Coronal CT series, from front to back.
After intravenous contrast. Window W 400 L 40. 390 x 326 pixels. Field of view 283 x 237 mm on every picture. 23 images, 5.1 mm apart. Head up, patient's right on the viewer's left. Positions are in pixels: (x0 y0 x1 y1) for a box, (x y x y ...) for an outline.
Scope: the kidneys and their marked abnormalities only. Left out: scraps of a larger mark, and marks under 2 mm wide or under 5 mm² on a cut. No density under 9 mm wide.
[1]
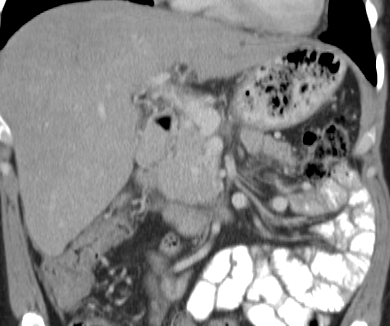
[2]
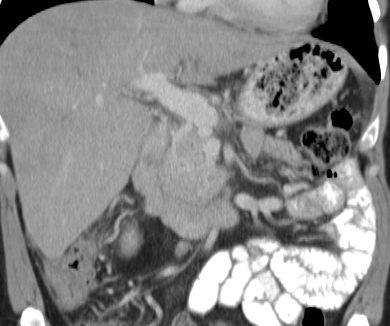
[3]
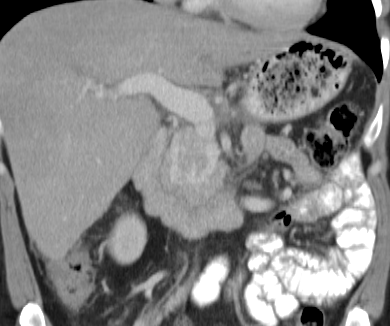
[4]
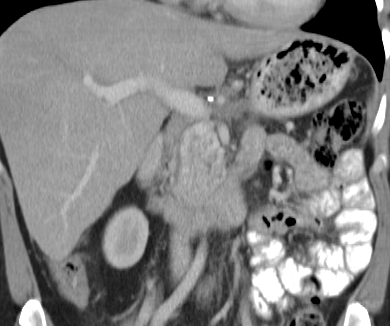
The right kidney comes into view on image 2. On image 3, right kidney (107 214 149 267). No lesion is marked on images 1 to 4.
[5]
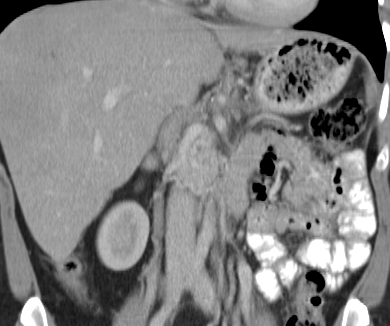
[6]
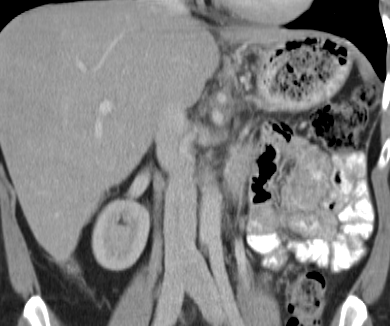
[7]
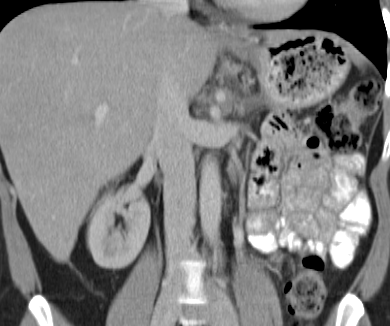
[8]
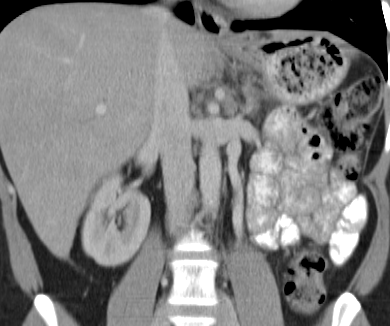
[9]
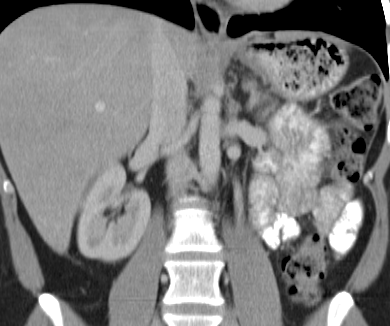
On image 9, right kidney (74 163 153 265). No lesion is marked on images 5 to 9.
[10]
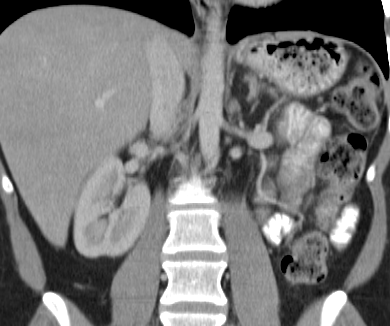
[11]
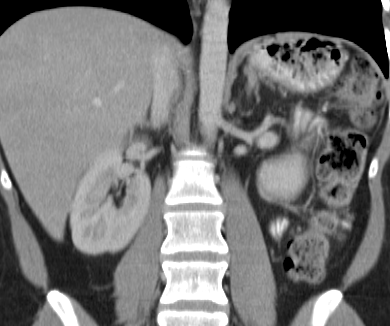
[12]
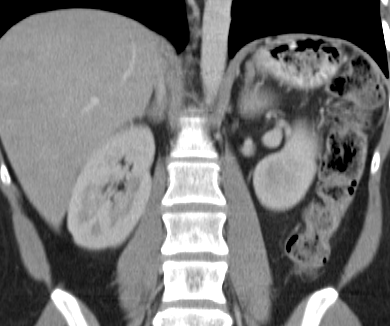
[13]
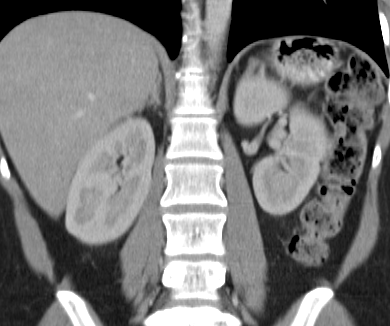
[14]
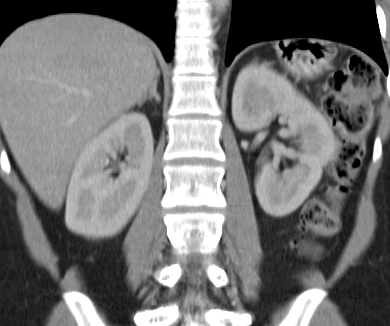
Left kidney: first seen on image 11. Image 12: right kidney (65 123 157 253). No lesion is marked on images 10 to 14.
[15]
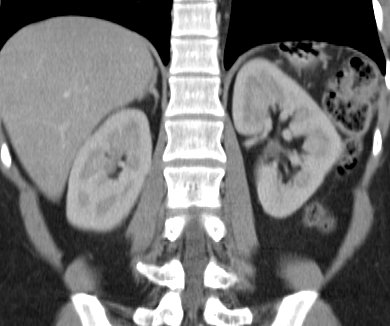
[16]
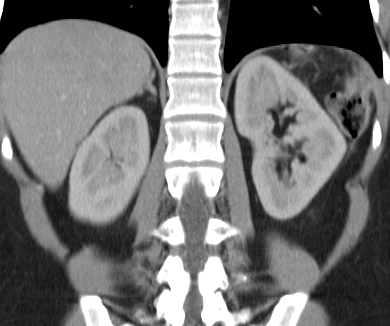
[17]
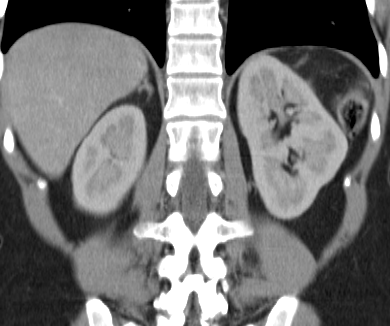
On image 15, right kidney (64 105 154 234) and left kidney (230 56 345 221). No lesion is marked on images 15 to 17.
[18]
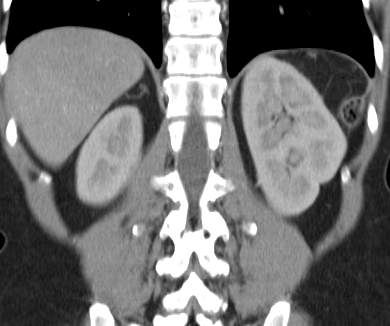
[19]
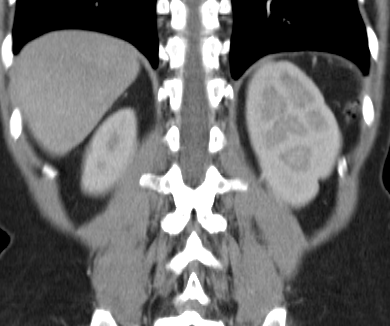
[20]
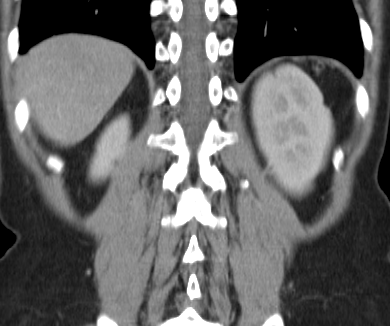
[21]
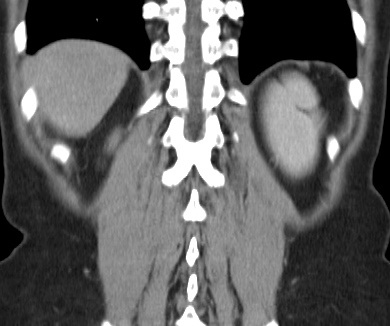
Image 21: right kidney (103 130 124 151) and left kidney (261 70 324 175). Images 18 to 21: no lesion recorded. The right kidney ends on image 21.
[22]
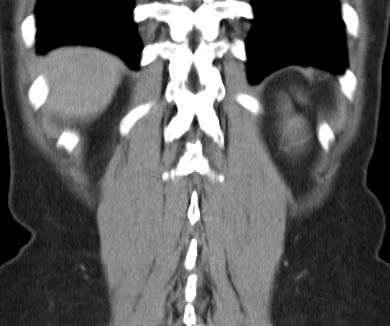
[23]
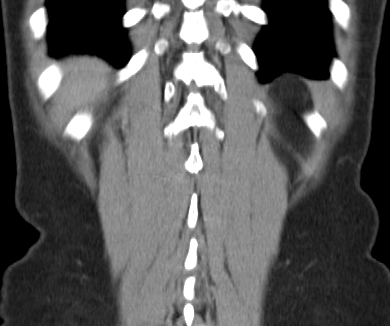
Images 22 to 23: no lesion recorded. The left kidney ends on image 22.
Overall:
Right kidney: about 14 cm long, about 240 mL of kidney tissue, no marked lesions.
Left kidney: about 12 cm long, about 230 mL of kidney tissue, no marked lesions.